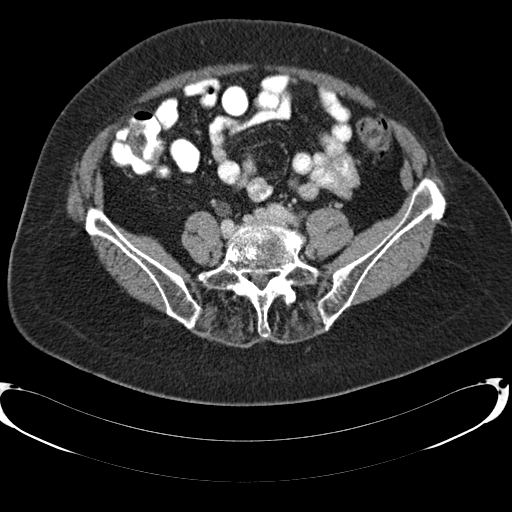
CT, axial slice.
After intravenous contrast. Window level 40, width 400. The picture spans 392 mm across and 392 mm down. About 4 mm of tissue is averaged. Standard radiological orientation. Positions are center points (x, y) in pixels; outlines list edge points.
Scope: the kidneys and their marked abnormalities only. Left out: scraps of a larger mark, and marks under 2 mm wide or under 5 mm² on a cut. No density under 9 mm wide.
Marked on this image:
The slice lies below the level of the kidneys, by roughly 5 cm; no kidney tissue is cut.